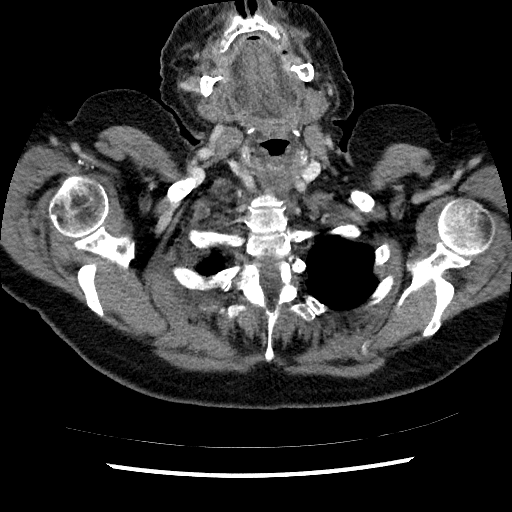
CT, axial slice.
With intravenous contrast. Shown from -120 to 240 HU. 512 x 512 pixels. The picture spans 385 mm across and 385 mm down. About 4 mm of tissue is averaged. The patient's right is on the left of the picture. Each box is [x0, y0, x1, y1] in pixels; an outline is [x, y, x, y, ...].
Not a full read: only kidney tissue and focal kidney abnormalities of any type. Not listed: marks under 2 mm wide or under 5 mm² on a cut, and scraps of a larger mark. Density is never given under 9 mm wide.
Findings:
The slice lies above the level of the kidneys, by roughly 20 cm; no kidney tissue is cut.